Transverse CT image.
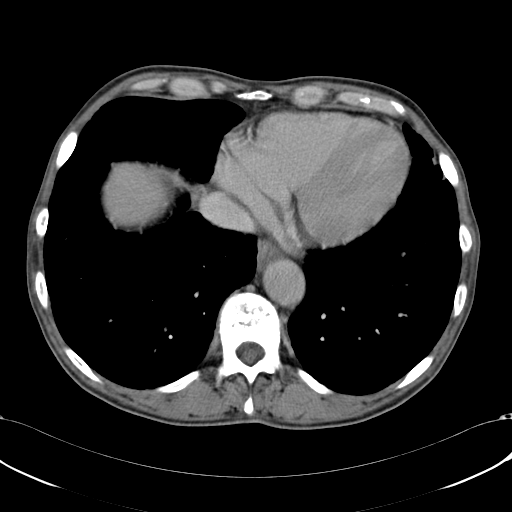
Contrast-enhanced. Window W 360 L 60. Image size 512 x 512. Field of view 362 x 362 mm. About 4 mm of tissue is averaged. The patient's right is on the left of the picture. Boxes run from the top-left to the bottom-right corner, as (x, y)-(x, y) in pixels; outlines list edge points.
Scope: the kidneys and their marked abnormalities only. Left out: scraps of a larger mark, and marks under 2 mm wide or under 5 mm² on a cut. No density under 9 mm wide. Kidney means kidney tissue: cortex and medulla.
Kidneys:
No kidney is on this slice, which lies roughly 5 cm above the level of the kidneys.